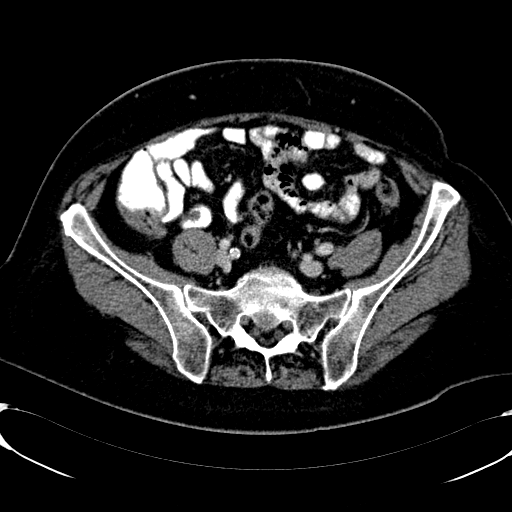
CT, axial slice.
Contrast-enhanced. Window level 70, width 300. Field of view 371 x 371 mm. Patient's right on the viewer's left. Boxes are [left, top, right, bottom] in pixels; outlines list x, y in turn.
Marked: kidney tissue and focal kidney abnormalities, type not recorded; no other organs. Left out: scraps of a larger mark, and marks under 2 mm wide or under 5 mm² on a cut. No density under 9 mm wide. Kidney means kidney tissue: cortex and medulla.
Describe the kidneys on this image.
The slice lies below the level of the kidneys, by roughly 6 cm; no kidney tissue is cut.